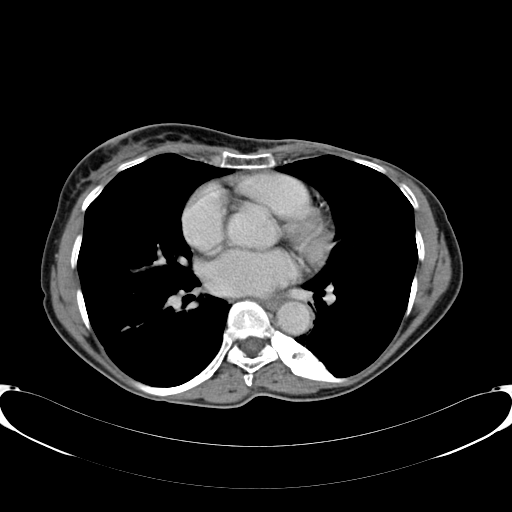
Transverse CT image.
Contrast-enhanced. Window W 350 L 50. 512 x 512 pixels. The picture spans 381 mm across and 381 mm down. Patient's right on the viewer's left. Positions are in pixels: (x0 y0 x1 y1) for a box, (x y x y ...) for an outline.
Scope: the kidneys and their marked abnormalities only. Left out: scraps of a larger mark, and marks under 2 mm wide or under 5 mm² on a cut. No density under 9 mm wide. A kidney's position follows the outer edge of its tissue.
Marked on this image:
This slice is about 10 cm above the level of the kidneys and shows no kidney.